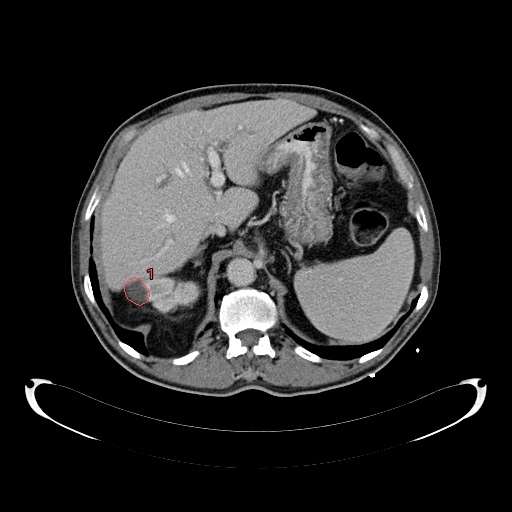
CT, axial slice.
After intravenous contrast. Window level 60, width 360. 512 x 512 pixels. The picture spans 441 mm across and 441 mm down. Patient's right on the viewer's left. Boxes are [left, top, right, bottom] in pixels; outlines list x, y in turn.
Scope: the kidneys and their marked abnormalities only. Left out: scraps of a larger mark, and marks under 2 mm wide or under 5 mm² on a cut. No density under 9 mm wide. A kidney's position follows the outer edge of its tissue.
Right kidney tissue: outline [153, 278, 173, 278, 178, 281, 194, 282, 200, 288, 200, 299, 194, 305, 181, 306, 173, 312, 172, 311, 162, 313, 156, 311, 150, 303, 146, 303, 148, 292, 142, 284, 142, 281, 150, 280]. The left kidney is not seen on this cut.
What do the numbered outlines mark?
1. Abnormality of the right kidney, lateral part, 2.2 x 1.8 cm, attenuation near 5 HU, close to water in density, lower than the kidney tissue beside it (about 105 HU).
Marked but not outlined on the picture:
The right kidney has an abnormality of 0.7 x 0.4 cm, at [172, 282, 179, 291].